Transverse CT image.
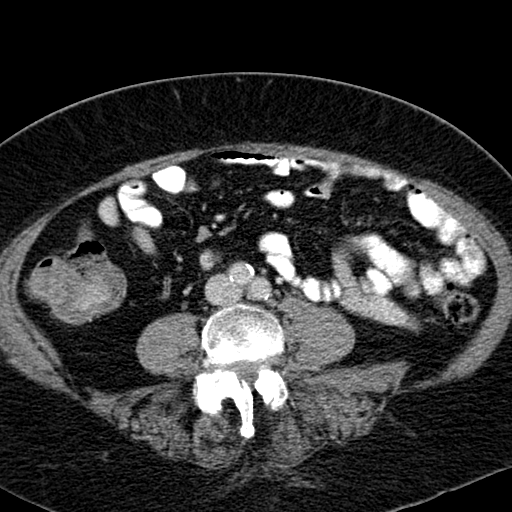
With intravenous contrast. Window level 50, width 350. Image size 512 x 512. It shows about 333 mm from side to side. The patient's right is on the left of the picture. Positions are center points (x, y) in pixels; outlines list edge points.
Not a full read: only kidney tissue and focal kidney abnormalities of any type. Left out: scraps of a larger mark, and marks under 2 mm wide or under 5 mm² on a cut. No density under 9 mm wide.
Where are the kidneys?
The slice lies below the level of the kidneys, by less than 3 cm; no kidney tissue is cut.
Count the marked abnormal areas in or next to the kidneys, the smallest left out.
None.